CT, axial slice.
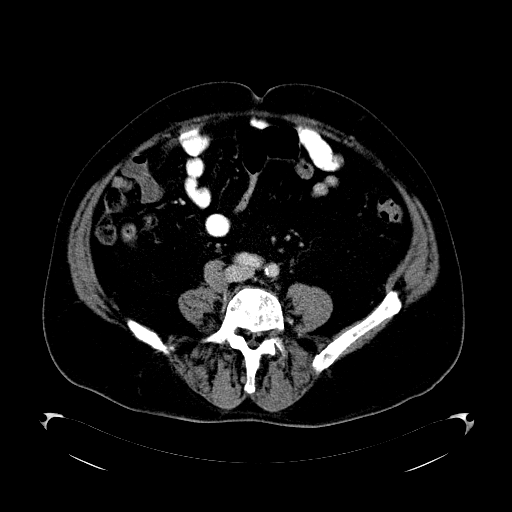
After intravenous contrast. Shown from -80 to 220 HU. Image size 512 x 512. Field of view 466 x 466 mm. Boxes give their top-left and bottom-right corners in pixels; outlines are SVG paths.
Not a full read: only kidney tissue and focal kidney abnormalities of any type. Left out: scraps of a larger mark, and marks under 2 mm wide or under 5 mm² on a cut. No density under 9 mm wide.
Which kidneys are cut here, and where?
The slice lies below the level of the kidneys, by roughly 6 cm; no kidney tissue is cut.
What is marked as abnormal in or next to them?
None.